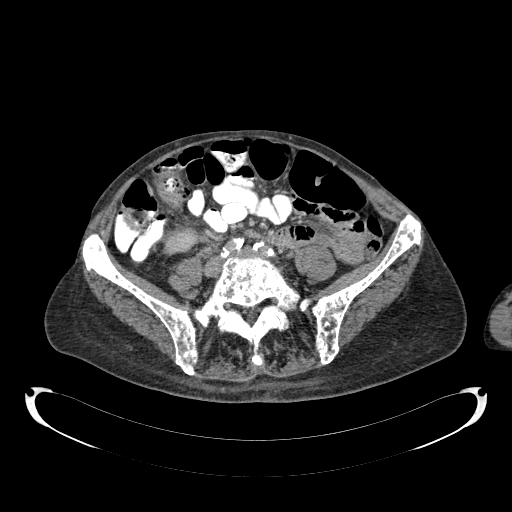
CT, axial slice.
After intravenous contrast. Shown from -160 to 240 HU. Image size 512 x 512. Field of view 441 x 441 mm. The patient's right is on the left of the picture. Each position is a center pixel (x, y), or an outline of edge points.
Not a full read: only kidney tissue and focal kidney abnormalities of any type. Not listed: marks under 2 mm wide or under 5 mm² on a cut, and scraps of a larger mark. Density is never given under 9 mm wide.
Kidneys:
Right kidney tissue: outline (175, 231) (188, 231) (195, 234) (196, 235) (196, 243) (191, 248) (184, 252) (177, 253) (174, 255) (168, 255) (165, 249) (166, 240) (168, 236). No left kidney on this image.
No focal abnormality is marked in the right kidney on this image.